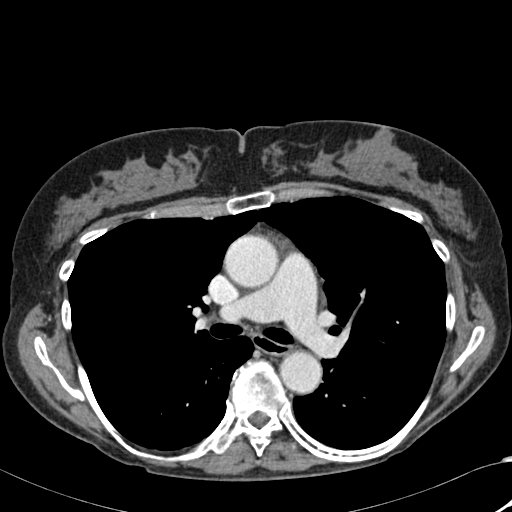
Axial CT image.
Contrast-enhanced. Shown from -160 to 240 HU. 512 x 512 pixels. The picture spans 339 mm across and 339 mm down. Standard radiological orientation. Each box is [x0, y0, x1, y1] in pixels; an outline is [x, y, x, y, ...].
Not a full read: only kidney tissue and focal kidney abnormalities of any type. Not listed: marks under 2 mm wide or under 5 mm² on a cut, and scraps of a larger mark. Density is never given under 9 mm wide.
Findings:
This slice is roughly 15 cm above the level of the kidney and shows no kidney.